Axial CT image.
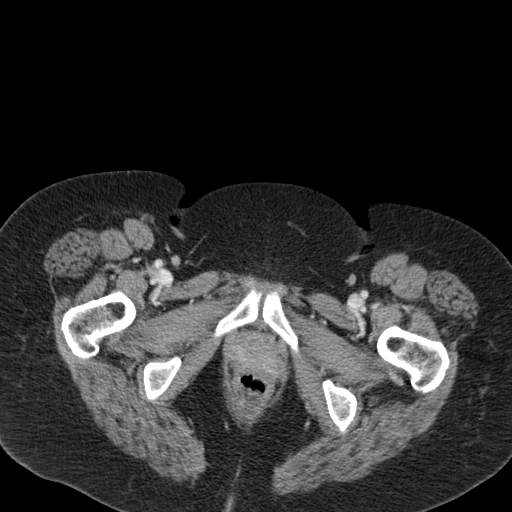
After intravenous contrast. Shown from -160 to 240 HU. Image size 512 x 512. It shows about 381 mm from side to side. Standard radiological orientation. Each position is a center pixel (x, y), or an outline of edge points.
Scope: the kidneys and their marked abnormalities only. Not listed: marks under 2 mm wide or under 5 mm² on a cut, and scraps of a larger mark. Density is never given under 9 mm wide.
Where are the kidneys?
The slice lies below the level of the kidneys, by about 18 cm; no kidney tissue is cut.
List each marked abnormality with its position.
None.